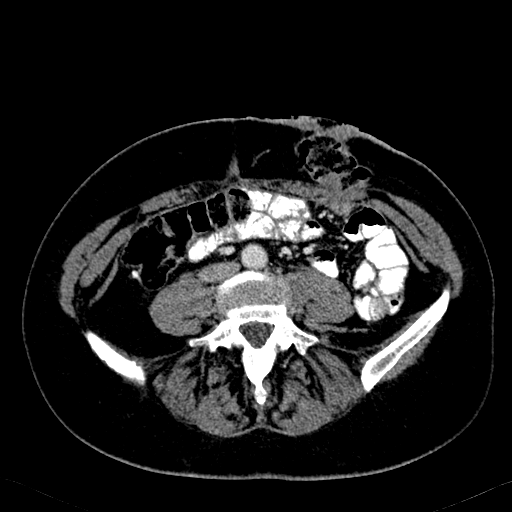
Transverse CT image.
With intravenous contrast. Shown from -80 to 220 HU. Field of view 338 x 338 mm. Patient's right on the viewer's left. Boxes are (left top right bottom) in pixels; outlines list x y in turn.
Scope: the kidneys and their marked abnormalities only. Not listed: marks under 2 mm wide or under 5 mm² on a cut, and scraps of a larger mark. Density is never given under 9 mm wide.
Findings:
This slice is less than 3 cm below the level of the kidneys and shows no kidney.